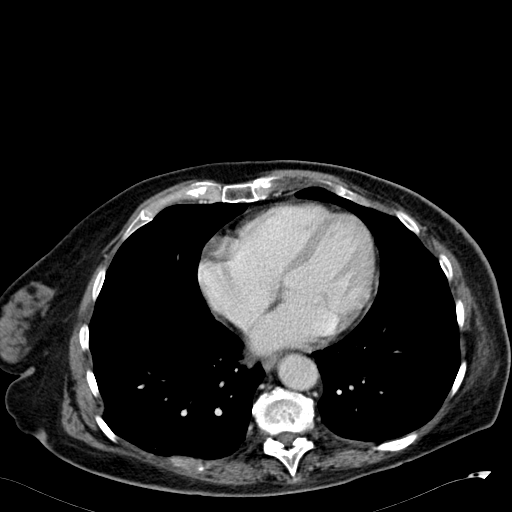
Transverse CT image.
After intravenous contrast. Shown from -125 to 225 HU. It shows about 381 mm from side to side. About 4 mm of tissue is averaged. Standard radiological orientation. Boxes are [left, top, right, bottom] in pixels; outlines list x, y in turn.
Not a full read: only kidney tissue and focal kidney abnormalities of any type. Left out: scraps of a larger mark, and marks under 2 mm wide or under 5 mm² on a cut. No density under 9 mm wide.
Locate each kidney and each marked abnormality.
The slice lies above the level of the kidneys, by about 5 cm; no kidney tissue is cut.